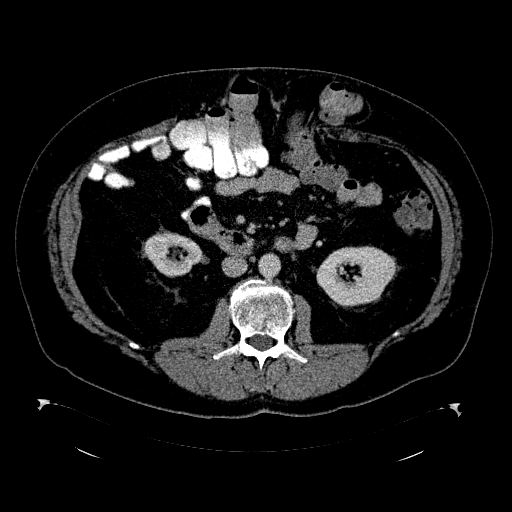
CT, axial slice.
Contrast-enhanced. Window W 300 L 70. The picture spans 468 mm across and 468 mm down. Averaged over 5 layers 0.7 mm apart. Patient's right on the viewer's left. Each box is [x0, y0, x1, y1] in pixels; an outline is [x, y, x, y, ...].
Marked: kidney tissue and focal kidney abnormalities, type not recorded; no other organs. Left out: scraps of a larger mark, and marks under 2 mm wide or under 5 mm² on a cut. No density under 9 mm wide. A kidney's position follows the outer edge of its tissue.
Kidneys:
Right kidney tissue: outline [171, 232, 185, 236, 196, 242, 202, 251, 202, 259, 200, 263, 194, 265, 187, 274, 180, 277, 169, 277, 164, 275, 156, 269, 145, 255, 145, 242, 147, 239, 154, 235]. Left kidney tissue: outline [359, 246, 370, 246, 378, 248, 395, 258, 396, 275, 384, 289, 382, 295, 374, 302, 367, 305, 342, 307, 332, 301, 318, 286, 318, 270, 323, 260, 332, 253, 345, 247].
No focal abnormality is marked in either kidney on this image.